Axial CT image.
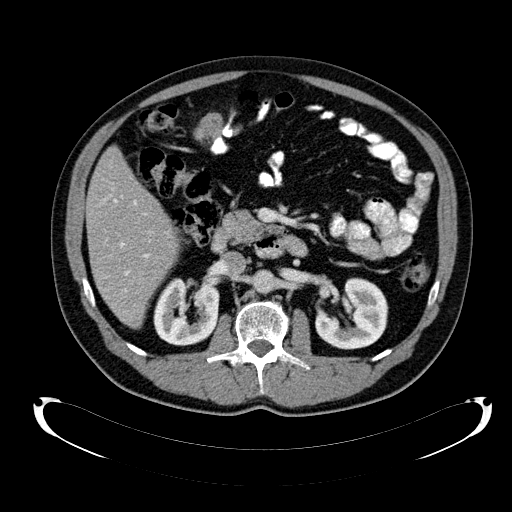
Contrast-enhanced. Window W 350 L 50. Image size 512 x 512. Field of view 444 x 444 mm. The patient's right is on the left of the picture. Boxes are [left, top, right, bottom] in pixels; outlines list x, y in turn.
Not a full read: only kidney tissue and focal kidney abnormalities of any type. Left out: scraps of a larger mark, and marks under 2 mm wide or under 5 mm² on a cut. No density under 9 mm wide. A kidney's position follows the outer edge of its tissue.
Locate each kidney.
Right kidney tissue: outline [175, 278, 181, 279, 185, 283, 186, 295, 184, 304, 180, 305, 174, 310, 174, 315, 176, 317, 183, 318, 189, 322, 190, 325, 195, 323, 201, 318, 198, 315, 199, 309, 194, 293, 205, 285, 214, 286, 219, 291, 220, 301, 218, 309, 218, 321, 215, 329, 205, 340, 190, 346, 178, 346, 162, 340, 157, 334, 154, 326, 154, 313, 157, 301, 164, 288]. Left kidney tissue: outline [349, 278, 361, 278, 370, 281, 379, 287, 386, 297, 388, 316, 387, 325, 383, 334, 372, 345, 354, 349, 342, 349, 332, 346, 318, 335, 315, 327, 315, 320, 318, 312, 322, 310, 329, 317, 336, 318, 339, 321, 339, 325, 342, 328, 344, 328, 347, 325, 350, 325, 353, 328, 355, 326, 353, 315, 356, 310, 356, 308, 350, 302, 345, 291, 345, 283], at the level of its middle third.
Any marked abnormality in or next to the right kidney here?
No. No focal abnormality is marked in the right kidney on this image.
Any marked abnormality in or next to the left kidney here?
No. No lesion is recorded in the left kidney on this cut.